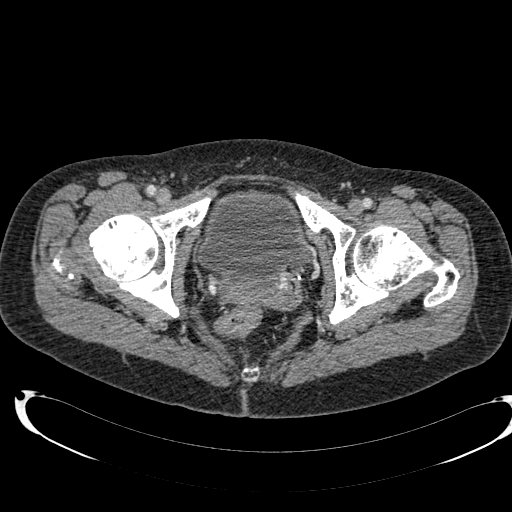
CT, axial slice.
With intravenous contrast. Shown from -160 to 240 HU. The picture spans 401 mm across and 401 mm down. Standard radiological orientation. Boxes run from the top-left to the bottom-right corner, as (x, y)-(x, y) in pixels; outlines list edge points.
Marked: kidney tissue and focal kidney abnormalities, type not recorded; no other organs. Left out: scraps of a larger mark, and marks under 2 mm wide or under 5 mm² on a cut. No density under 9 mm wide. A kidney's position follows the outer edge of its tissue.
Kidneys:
The slice lies below the level of the kidneys, by roughly 14 cm; no kidney tissue is cut.